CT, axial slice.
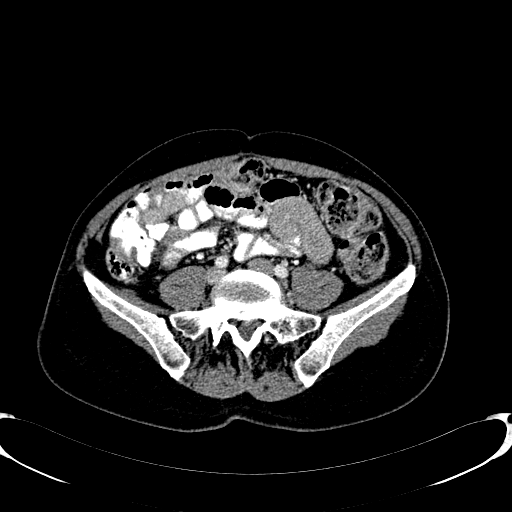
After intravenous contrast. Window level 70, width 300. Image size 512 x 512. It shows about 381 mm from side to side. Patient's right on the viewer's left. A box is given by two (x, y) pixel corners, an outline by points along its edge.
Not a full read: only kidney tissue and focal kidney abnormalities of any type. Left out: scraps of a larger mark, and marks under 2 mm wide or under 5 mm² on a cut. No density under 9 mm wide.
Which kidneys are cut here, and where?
This slice is roughly 6 cm below the level of the kidneys and shows no kidney.
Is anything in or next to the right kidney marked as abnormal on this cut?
No.
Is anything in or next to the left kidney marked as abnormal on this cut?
No.